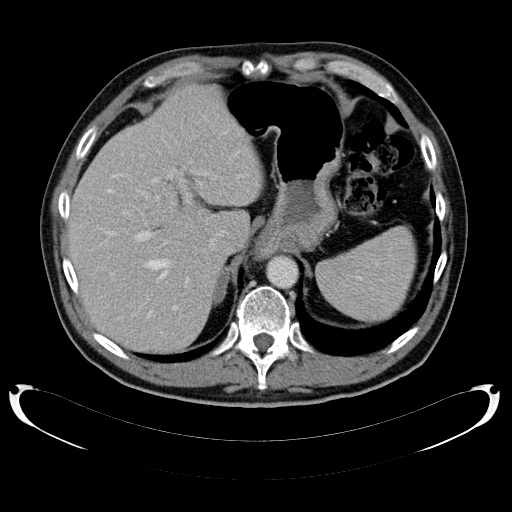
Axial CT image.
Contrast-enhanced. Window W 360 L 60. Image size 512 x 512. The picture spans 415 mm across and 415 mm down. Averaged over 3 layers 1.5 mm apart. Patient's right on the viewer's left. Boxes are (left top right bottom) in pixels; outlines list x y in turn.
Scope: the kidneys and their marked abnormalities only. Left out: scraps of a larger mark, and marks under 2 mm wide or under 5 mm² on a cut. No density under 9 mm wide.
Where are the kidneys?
No kidney is on this slice, which lies roughly 3 cm above the level of the kidneys.
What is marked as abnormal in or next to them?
None.